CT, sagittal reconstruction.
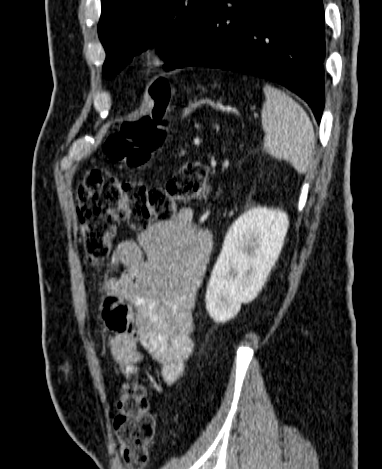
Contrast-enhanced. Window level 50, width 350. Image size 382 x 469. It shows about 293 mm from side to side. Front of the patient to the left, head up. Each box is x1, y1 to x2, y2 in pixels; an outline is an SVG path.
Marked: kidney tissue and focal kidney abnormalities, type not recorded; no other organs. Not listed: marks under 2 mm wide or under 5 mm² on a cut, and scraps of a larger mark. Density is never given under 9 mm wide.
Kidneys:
Left kidney x1=203 y1=205 x2=291 y2=326.
The left kidney shows no marked focal lesion here.